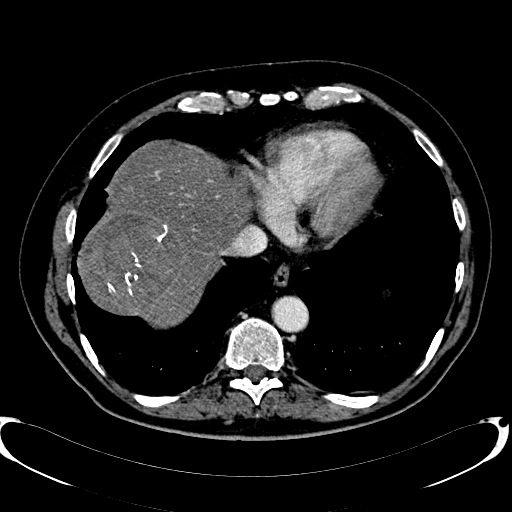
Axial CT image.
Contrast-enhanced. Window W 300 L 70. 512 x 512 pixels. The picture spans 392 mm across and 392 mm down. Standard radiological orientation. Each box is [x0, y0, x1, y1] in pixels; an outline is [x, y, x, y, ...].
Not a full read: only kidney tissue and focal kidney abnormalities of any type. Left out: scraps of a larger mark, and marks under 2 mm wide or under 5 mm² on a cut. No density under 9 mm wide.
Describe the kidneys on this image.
The slice lies above the level of the kidneys, by about 6 cm; no kidney tissue is cut.